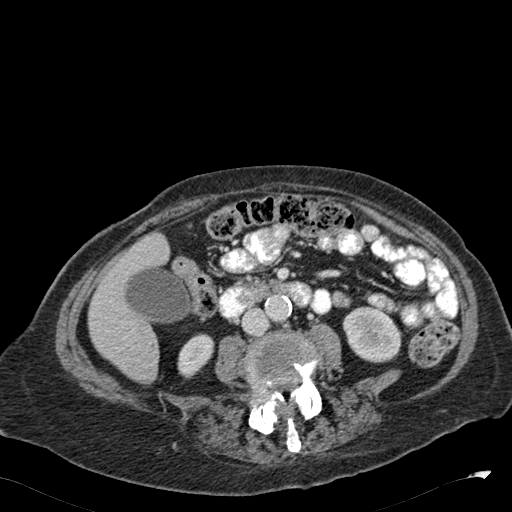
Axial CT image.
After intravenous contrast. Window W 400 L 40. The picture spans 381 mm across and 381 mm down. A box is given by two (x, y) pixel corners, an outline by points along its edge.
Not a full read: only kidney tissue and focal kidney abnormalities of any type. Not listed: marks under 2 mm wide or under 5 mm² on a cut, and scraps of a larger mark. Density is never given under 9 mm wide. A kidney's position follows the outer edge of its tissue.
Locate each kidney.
Right kidney tissue: (177, 333)-(216, 379); the slice crosses its lower third. Left kidney (342, 305)-(402, 365), cut through its lower third.
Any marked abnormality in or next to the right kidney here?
No. The right kidney shows no marked focal lesion here.
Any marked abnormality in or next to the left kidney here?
No. No focal abnormality is marked in the left kidney on this image.